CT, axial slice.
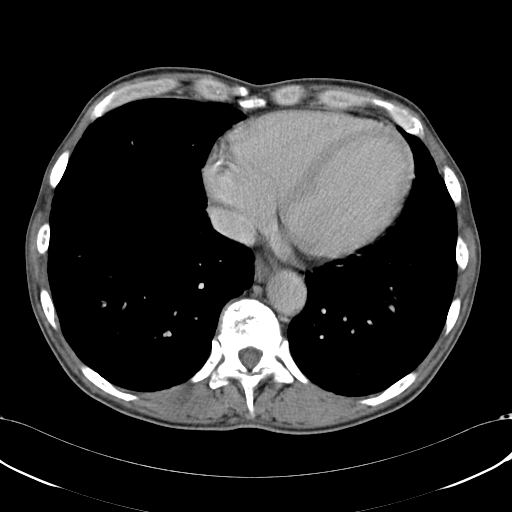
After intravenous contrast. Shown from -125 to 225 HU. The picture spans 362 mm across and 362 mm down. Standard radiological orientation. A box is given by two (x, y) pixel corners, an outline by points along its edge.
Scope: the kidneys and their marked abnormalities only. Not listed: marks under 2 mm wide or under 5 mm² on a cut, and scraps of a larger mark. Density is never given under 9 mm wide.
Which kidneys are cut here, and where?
The slice lies above the level of the kidneys, by about 6 cm; no kidney tissue is cut.
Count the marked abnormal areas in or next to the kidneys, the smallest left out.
None.